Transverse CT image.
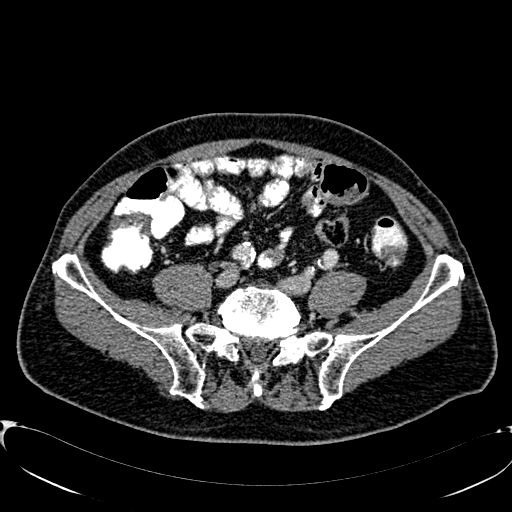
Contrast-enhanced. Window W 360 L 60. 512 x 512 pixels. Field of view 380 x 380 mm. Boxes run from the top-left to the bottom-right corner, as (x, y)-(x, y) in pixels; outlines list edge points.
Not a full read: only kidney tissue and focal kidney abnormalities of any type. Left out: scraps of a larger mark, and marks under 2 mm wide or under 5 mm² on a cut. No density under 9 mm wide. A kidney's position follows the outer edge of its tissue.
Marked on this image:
No kidney is on this slice, which lies about 7 cm below the level of the kidney.